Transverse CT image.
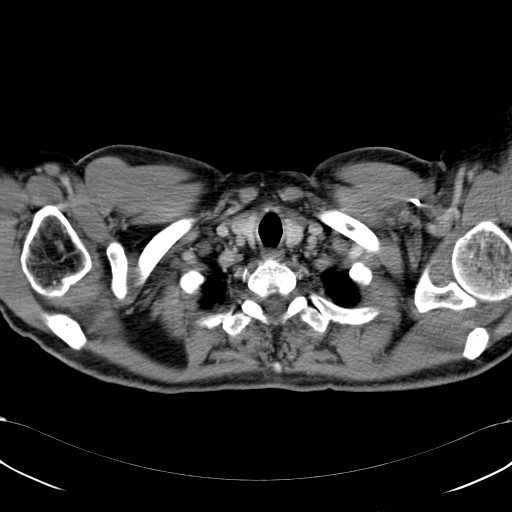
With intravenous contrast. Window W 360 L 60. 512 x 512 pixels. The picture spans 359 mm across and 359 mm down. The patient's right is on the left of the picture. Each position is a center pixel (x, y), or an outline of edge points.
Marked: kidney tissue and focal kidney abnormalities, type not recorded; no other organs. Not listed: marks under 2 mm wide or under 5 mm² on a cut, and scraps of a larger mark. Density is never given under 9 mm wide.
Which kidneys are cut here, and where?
The slice lies above the level of the kidneys, by roughly 28 cm; no kidney tissue is cut.
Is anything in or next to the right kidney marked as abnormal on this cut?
No.
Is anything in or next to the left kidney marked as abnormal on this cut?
No.